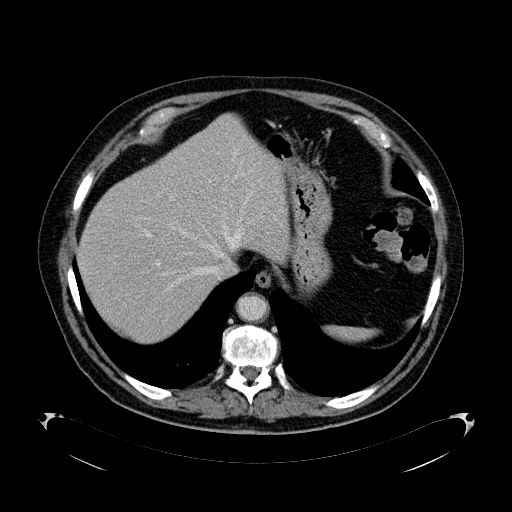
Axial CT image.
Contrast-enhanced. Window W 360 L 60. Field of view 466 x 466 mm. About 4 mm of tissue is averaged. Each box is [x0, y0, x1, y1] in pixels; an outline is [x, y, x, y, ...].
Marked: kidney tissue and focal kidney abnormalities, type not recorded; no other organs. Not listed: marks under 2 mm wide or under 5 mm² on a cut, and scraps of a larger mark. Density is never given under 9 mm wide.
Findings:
This slice is roughly 8 cm above the level of the kidneys and shows no kidney.